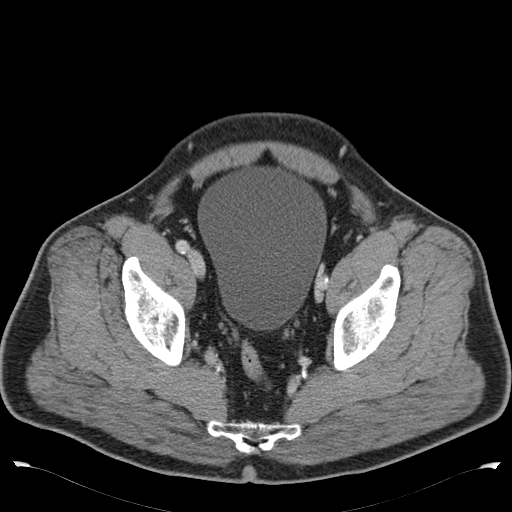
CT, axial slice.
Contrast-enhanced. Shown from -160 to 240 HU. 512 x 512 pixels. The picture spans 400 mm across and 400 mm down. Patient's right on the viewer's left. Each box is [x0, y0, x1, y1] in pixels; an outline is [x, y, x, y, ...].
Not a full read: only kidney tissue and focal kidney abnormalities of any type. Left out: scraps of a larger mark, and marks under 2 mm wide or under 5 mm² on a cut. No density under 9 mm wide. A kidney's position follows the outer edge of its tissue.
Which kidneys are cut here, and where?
No kidney is on this slice, which lies about 14 cm below the level of the kidneys.
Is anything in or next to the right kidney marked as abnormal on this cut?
No.
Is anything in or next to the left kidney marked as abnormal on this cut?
No.